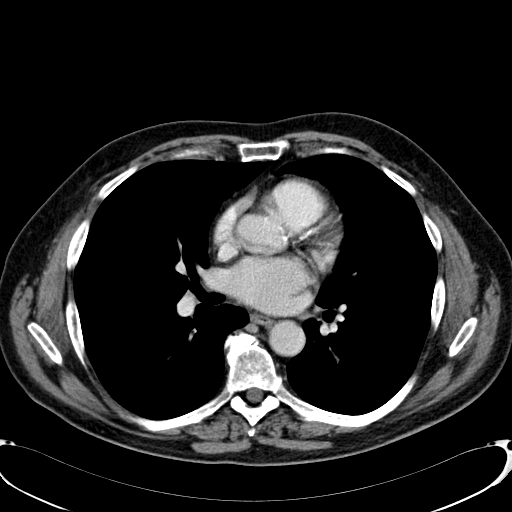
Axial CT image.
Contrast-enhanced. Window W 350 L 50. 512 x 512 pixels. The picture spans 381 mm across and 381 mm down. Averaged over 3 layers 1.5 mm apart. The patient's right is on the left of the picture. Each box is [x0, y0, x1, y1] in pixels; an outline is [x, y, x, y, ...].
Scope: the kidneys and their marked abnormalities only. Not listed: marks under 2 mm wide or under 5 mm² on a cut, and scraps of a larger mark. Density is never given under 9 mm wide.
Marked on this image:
This slice is about 15 cm above the level of the kidneys and shows no kidney.